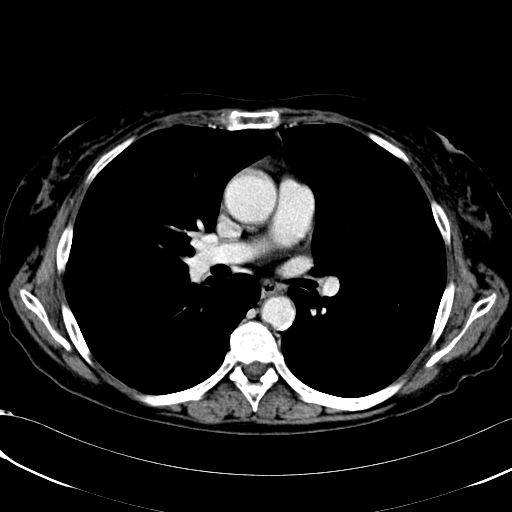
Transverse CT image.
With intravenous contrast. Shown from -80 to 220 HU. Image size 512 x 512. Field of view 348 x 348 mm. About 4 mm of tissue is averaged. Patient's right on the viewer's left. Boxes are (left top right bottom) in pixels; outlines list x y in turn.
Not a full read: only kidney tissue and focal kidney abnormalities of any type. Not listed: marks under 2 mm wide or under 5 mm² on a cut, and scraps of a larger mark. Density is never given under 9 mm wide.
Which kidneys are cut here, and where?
No kidney is on this slice, which lies roughly 15 cm above the level of the kidneys.
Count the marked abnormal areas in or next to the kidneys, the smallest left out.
None.